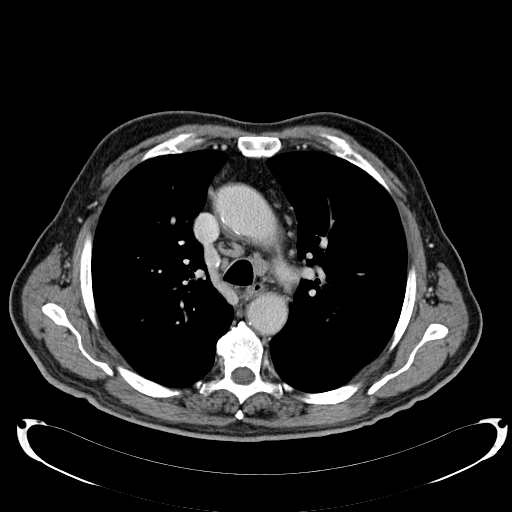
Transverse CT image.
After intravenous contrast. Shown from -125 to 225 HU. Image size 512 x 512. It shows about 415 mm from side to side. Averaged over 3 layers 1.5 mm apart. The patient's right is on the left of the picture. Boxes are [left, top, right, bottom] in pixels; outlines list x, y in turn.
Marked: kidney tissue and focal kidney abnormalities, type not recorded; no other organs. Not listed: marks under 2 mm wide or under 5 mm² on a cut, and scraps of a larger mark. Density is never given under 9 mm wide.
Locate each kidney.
No kidney is on this slice, which lies roughly 21 cm above the level of the kidneys.
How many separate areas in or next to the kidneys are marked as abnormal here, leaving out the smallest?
None.